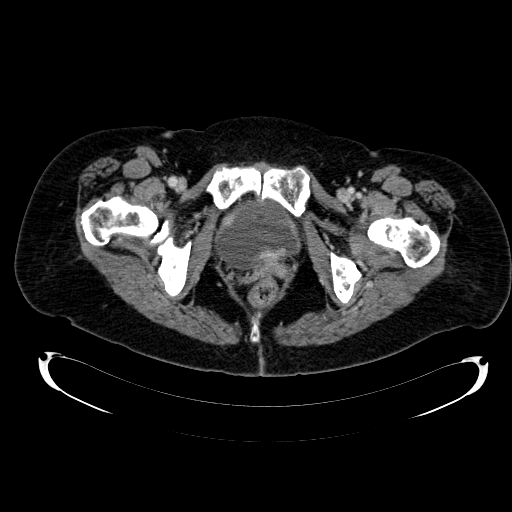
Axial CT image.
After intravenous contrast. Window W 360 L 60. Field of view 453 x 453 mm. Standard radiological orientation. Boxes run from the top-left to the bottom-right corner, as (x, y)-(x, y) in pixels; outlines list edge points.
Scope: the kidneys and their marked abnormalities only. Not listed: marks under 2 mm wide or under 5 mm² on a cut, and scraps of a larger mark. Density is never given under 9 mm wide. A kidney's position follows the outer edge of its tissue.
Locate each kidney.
No kidney is on this slice, which lies about 18 cm below the level of the kidneys.
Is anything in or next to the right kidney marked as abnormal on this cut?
No.
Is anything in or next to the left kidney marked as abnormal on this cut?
No.